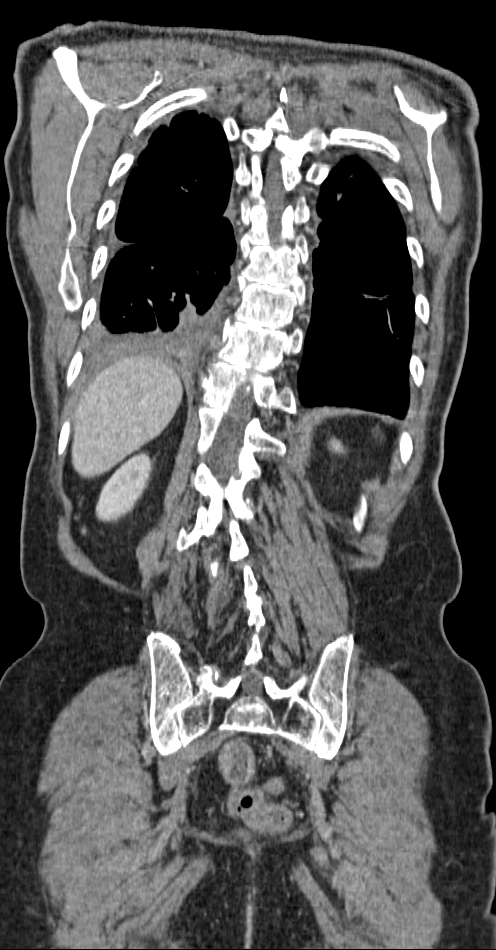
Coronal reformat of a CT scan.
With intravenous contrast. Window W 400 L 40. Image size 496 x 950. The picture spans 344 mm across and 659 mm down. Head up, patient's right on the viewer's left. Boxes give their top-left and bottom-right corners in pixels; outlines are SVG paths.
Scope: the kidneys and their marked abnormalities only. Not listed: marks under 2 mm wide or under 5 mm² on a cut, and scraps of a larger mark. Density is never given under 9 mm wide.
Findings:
Right kidney x1=97 y1=452 x2=151 y2=521. Left kidney tissue: x1=329 y1=437 x2=345 y2=452.
No focal abnormality is marked in either kidney on this image.